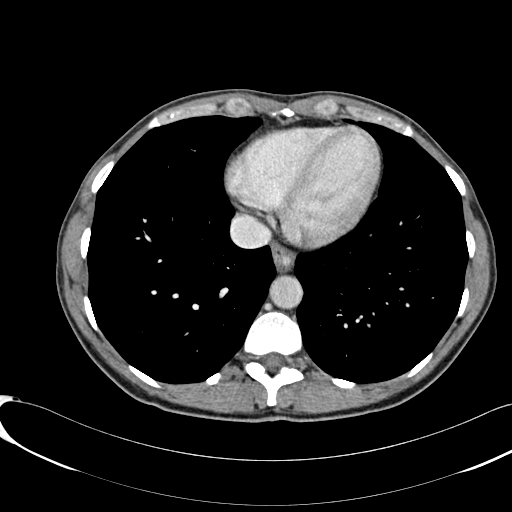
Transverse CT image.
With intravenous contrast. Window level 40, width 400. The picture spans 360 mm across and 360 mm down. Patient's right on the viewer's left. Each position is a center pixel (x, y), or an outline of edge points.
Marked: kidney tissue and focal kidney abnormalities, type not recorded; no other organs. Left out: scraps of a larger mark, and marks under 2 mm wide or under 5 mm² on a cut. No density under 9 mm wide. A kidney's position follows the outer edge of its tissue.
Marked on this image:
No kidney is on this slice, which lies about 4 cm above the level of the kidneys.